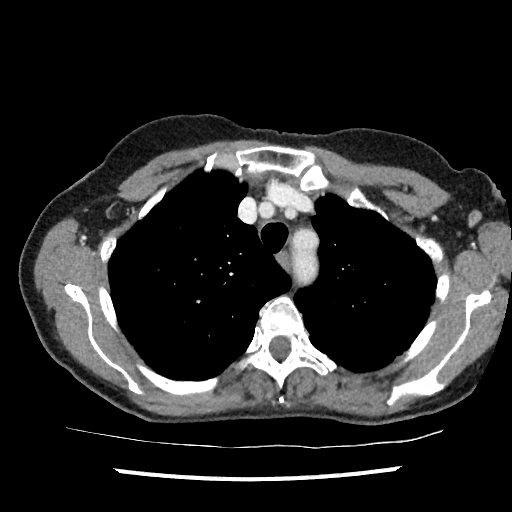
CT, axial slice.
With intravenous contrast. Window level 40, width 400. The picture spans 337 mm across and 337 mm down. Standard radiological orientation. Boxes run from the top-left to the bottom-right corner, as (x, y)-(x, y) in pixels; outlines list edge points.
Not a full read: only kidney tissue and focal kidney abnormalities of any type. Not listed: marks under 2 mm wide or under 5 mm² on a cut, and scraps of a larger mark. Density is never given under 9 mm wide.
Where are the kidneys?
No kidney is on this slice, which lies about 22 cm above the level of the kidneys.
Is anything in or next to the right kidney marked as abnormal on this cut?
No.
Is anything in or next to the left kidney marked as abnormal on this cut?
No.